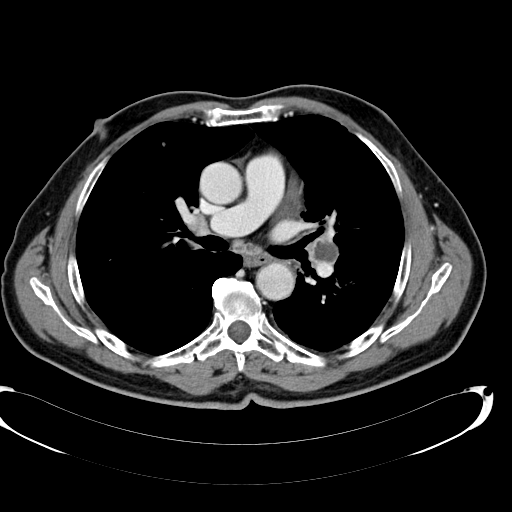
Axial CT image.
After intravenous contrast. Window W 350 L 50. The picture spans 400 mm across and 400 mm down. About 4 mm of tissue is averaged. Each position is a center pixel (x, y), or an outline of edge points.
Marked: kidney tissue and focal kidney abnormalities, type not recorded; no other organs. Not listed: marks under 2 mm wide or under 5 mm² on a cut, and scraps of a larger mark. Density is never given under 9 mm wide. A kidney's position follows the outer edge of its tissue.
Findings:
This slice is about 17 cm above the level of the kidney and shows no kidney.